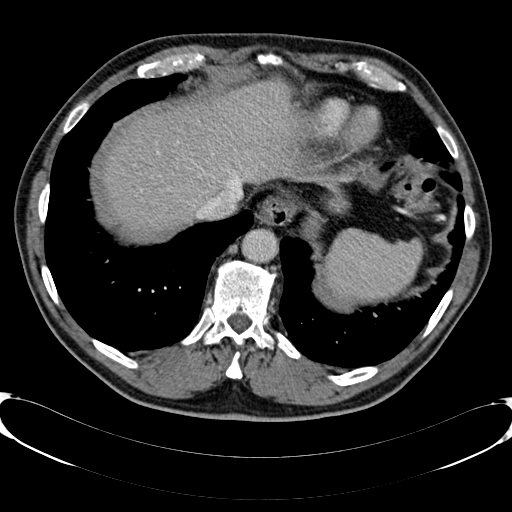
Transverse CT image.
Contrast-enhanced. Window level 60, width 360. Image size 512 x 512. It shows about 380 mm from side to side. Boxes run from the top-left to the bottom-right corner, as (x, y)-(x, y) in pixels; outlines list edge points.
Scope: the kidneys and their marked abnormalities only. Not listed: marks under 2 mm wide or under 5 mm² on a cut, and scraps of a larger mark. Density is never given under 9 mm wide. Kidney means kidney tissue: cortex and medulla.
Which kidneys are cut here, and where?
No kidney is on this slice, which lies about 4 cm above the level of the kidneys.
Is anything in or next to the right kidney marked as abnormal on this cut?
No.
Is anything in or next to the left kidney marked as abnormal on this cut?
No.